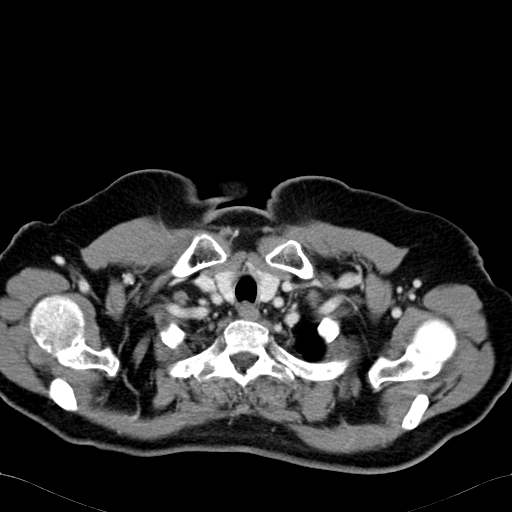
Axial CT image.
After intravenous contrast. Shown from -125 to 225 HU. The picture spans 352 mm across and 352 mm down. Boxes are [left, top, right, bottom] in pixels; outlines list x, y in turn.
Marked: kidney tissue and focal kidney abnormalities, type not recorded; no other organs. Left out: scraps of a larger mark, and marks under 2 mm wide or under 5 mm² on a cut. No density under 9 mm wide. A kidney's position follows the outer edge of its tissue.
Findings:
The slice lies above the level of the kidney, by roughly 25 cm; no kidney tissue is cut.